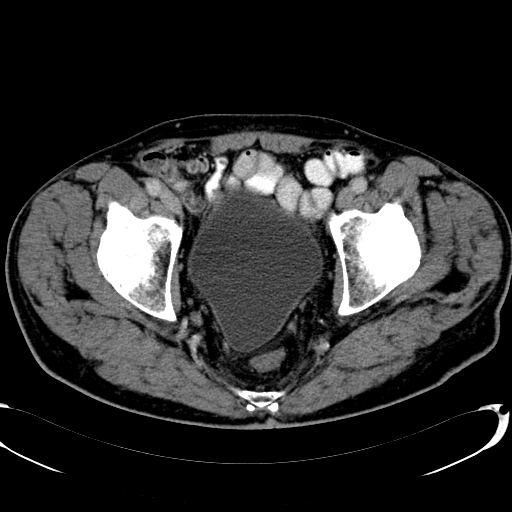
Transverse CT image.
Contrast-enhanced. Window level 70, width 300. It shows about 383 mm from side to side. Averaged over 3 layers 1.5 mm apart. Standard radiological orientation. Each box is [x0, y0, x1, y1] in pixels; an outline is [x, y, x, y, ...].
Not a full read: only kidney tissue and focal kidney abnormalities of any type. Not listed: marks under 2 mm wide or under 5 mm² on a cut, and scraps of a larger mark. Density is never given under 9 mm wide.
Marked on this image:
No kidney is on this slice, which lies about 8 cm below the level of the kidneys.